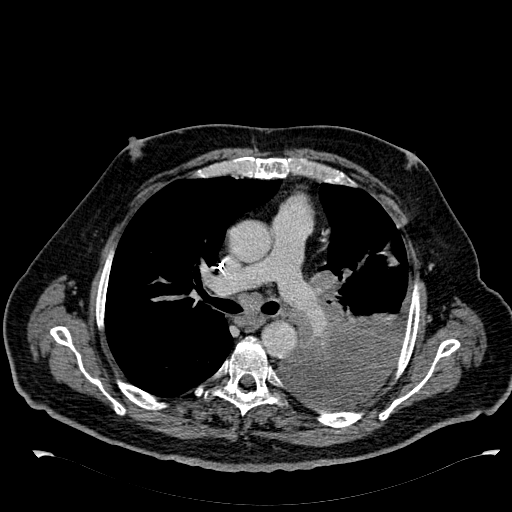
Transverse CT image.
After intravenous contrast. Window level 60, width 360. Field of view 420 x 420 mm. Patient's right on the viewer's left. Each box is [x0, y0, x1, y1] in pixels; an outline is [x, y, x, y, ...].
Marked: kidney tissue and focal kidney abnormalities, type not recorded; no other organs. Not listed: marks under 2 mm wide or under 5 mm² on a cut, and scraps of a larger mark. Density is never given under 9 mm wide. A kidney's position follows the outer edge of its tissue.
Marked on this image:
The slice lies above the level of the kidneys, by about 17 cm; no kidney tissue is cut.